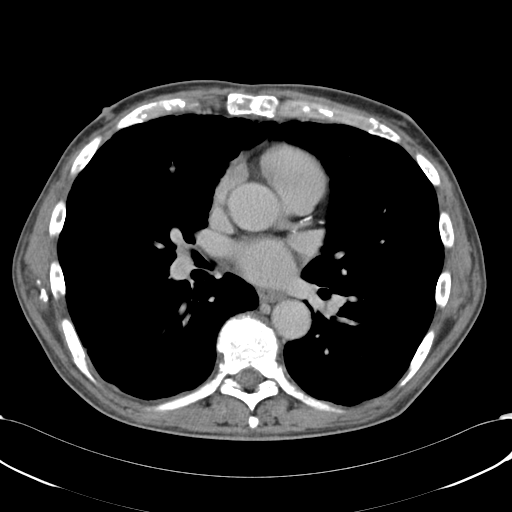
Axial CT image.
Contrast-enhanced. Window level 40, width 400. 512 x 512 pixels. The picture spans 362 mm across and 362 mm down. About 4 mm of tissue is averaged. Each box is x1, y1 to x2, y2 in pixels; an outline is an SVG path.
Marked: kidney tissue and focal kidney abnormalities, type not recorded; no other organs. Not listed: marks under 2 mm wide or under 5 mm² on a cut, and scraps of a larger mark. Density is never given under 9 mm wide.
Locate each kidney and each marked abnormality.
The slice lies above the level of the kidneys, by about 12 cm; no kidney tissue is cut.